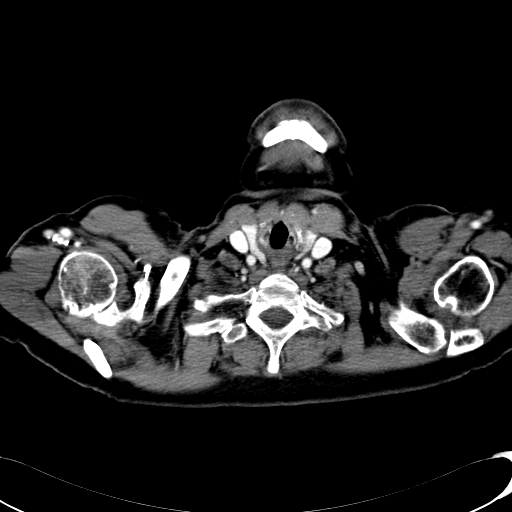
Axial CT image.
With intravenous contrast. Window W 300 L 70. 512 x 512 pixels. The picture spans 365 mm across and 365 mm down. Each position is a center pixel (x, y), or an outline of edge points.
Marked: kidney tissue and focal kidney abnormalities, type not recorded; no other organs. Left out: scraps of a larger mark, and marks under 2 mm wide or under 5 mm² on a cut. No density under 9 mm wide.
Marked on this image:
The slice lies above the level of the kidneys, by about 24 cm; no kidney tissue is cut.